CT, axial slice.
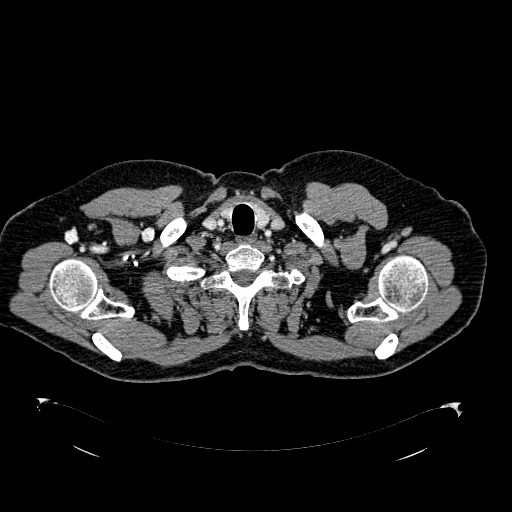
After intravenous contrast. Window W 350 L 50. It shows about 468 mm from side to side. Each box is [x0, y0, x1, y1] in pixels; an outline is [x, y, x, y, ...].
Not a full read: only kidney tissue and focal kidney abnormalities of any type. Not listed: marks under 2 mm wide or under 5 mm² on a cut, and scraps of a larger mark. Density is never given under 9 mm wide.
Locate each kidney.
This slice is roughly 27 cm above the level of the kidneys and shows no kidney.
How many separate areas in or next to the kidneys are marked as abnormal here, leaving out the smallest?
None.